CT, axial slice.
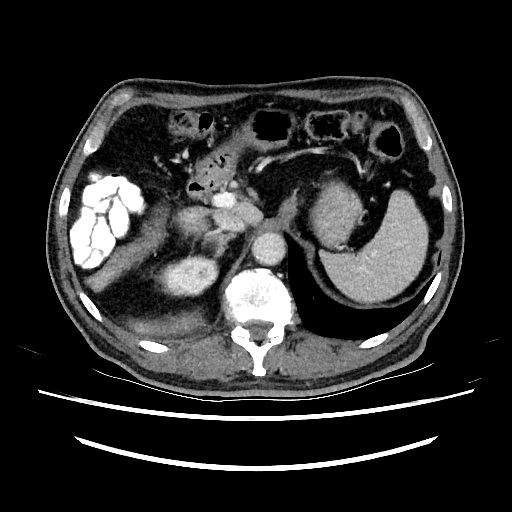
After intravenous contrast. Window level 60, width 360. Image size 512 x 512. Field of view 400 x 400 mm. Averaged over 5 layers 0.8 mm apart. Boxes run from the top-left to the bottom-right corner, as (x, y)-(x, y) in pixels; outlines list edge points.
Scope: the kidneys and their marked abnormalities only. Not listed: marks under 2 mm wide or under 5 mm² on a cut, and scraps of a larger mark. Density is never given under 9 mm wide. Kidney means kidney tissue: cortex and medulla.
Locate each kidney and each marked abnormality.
Right kidney tissue: outline (191, 257) (207, 257) (211, 259) (217, 267) (217, 278) (200, 295) (182, 295) (167, 292) (164, 289) (163, 285) (163, 276) (166, 270) (176, 263); the slice crosses its upper pole. No left kidney on this image.
No focal abnormality is marked in the right kidney on this image.